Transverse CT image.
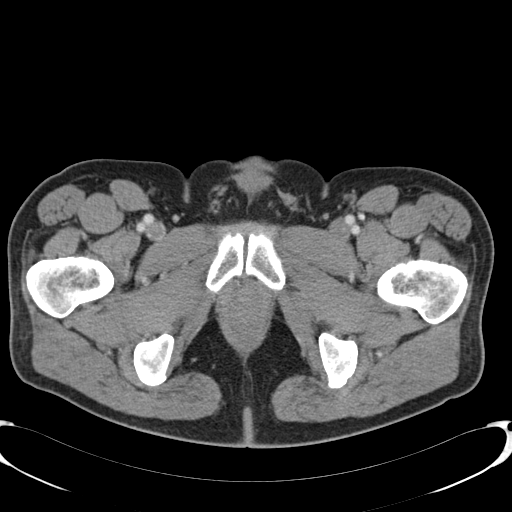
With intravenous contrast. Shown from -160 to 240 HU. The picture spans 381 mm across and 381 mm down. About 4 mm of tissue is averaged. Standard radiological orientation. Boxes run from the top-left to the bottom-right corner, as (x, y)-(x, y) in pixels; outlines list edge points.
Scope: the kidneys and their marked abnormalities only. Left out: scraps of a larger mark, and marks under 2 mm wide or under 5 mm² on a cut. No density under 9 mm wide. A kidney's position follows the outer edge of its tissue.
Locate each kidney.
No kidney is on this slice, which lies roughly 24 cm below the level of the kidneys.
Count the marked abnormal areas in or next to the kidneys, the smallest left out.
None.